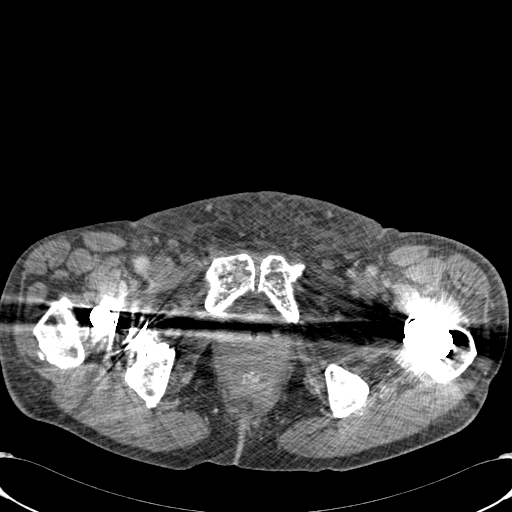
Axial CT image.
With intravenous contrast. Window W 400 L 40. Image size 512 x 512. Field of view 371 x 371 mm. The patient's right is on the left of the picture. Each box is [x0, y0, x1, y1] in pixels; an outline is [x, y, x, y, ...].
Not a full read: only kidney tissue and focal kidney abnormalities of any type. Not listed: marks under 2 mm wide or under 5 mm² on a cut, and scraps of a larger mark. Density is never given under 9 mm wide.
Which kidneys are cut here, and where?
The slice lies below the level of the kidneys, by roughly 18 cm; no kidney tissue is cut.
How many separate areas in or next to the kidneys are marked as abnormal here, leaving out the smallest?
None.